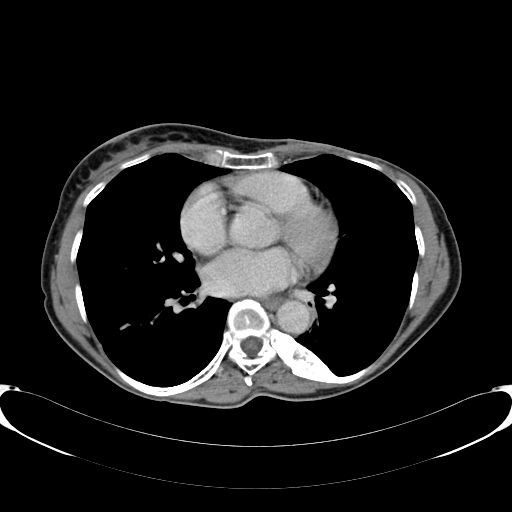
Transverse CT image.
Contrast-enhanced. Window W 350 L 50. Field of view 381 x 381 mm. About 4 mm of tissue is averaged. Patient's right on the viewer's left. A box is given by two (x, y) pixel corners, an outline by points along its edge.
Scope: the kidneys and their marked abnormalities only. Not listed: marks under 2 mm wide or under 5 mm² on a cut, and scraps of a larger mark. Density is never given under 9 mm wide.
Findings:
This slice is about 10 cm above the level of the kidneys and shows no kidney.